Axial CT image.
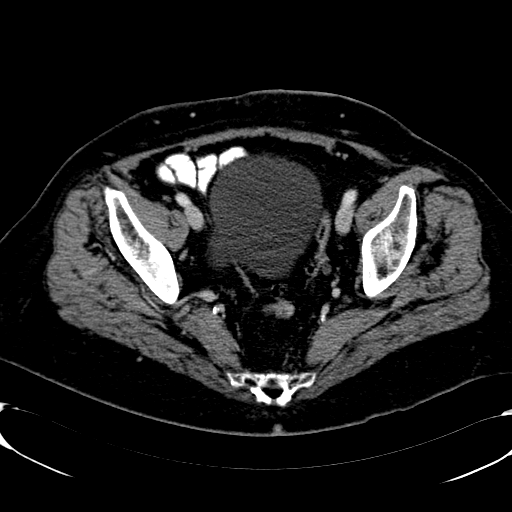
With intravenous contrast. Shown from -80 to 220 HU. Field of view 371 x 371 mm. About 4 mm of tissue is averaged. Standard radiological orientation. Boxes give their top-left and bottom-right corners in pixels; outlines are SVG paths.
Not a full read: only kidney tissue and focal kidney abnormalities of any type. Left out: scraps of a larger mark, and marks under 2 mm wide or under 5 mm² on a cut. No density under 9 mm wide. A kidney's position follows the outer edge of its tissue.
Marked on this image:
No kidney is on this slice, which lies about 12 cm below the level of the kidneys.